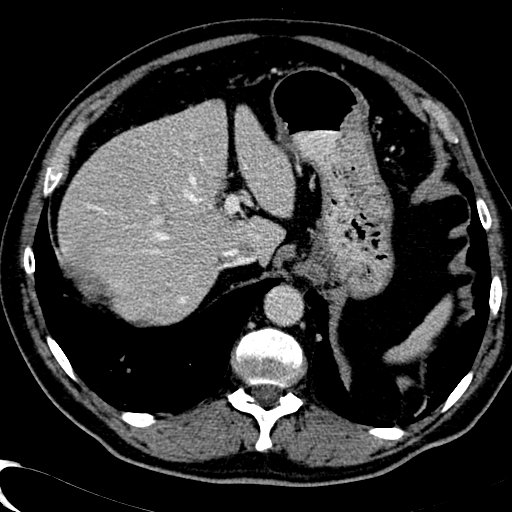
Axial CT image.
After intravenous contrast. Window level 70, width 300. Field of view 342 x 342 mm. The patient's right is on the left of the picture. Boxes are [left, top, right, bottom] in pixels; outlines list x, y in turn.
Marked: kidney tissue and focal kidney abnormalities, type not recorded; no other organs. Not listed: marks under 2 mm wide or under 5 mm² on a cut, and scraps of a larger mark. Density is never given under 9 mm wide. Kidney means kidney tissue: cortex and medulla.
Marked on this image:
The slice lies above the level of the kidneys, by about 3 cm; no kidney tissue is cut.